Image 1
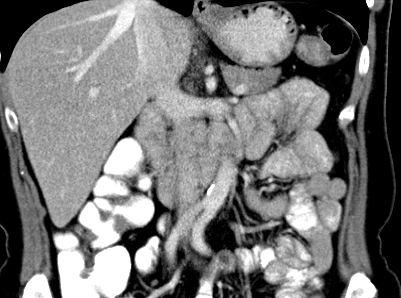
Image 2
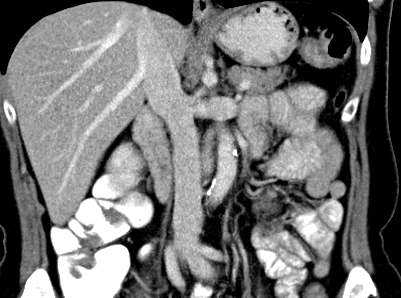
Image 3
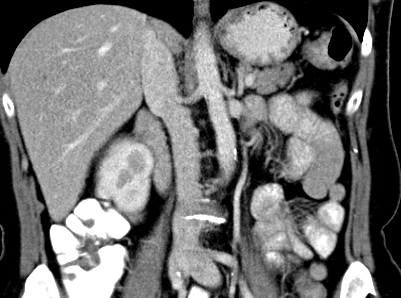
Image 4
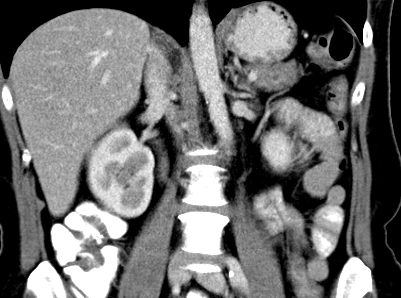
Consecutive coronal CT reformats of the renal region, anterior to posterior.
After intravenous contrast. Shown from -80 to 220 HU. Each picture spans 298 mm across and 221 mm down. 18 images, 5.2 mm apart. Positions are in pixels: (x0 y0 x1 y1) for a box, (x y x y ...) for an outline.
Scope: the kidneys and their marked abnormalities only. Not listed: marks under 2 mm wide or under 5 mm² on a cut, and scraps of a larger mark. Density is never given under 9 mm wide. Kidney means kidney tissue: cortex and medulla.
The right kidney comes into view on image 2. The left kidney comes into view on image 4. On image 4, right kidney (86 124 156 219) and left kidney (261 129 295 170). Images 1 to 4: no lesion recorded.
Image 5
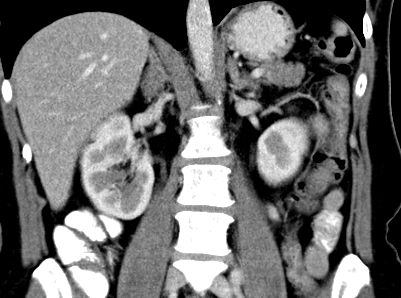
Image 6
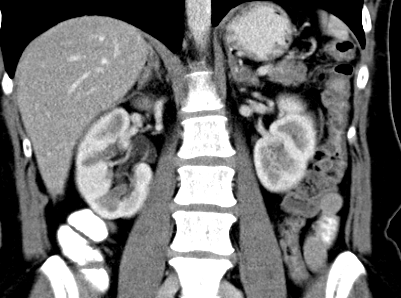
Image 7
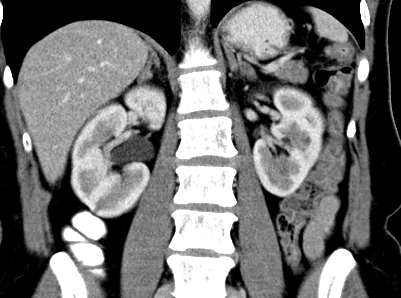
On image 6, left kidney (252 96 318 194). No lesion is marked on images 5 to 7.
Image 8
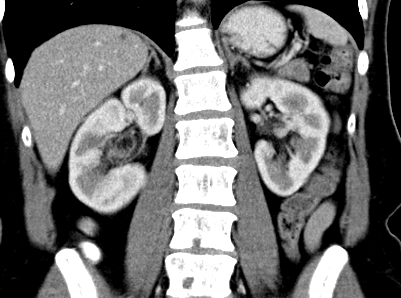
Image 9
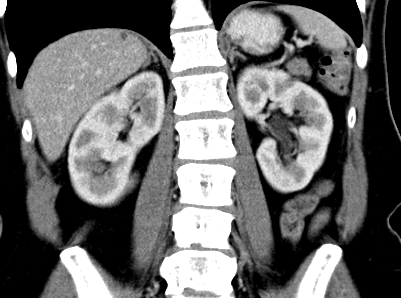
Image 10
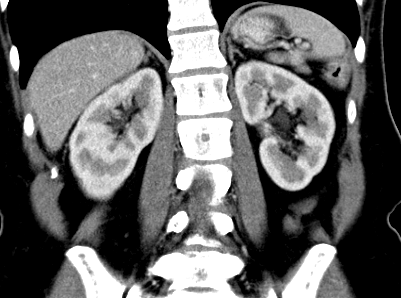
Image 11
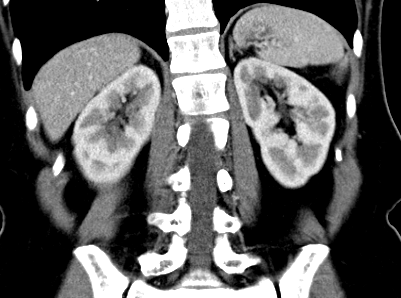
Image 11: right kidney (71 64 163 187) and left kidney (232 57 337 189). No lesion is marked on images 8 to 11.
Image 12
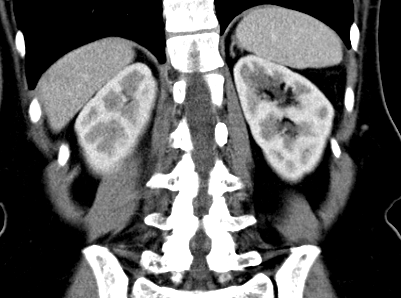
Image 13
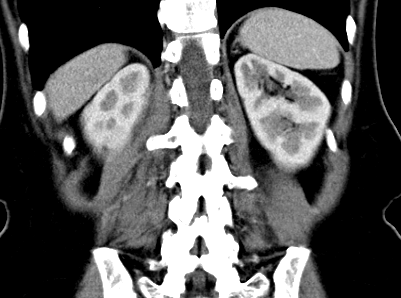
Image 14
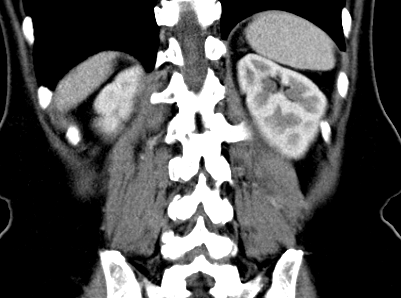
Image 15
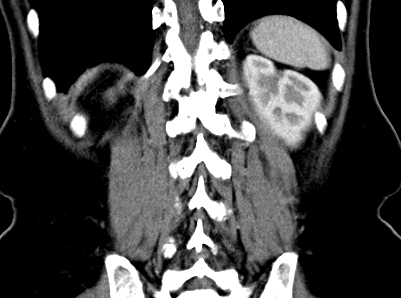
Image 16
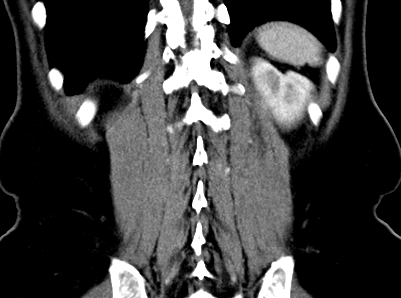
Image 14: right kidney (92 68 142 140) and left kidney (236 52 328 158). No lesion is marked on images 12 to 16. The right kidney ends on image 14.
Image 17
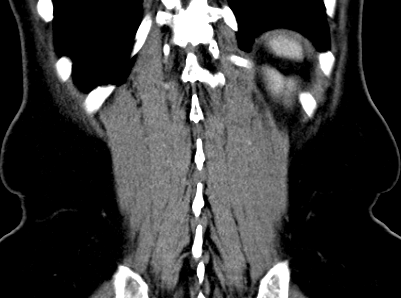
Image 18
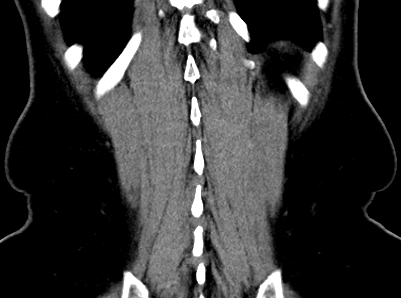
No lesion is marked on images 17 to 18. The left kidney ends on image 17.
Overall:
The right kidney measures about 12.5 cm from pole to pole (tissue volume about 180 mL), with no marked lesions.
Left kidney: about 11.5 cm long, about 180 mL of kidney tissue, no marked lesions.